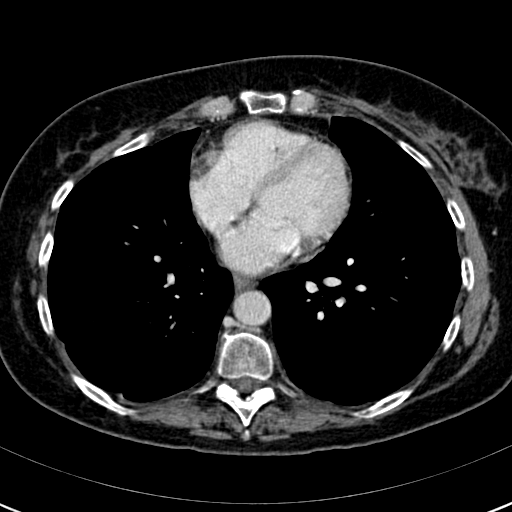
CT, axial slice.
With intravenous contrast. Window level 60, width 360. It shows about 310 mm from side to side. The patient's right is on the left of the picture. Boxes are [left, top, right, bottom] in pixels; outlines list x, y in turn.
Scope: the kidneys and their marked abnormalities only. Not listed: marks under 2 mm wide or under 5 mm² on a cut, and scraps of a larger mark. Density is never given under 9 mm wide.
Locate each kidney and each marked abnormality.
This slice is about 8 cm above the level of the kidneys and shows no kidney.